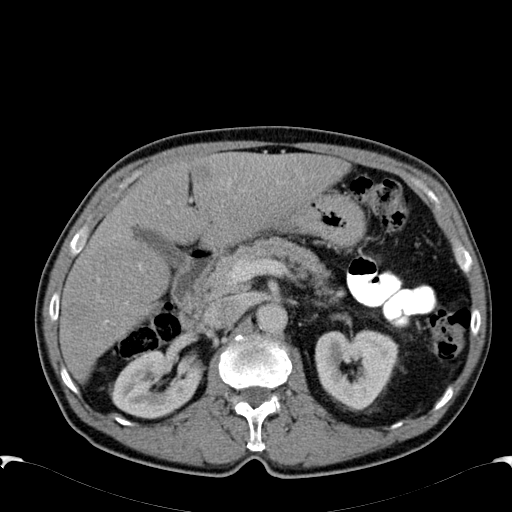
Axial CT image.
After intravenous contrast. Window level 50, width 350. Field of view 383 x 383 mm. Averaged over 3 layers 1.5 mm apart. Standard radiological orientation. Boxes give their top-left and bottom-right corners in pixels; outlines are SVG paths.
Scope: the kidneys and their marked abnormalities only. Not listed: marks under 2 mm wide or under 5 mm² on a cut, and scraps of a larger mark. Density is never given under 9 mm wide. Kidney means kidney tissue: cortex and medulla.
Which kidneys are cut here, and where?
The right renal parenchyma is at x1=111 y1=349 x2=205 y2=420, cut through its interpolar region. Left kidney x1=313 y1=328 x2=399 y2=411.
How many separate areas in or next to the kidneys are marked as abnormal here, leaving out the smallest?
None.
No focal abnormality is marked in either kidney on this image.